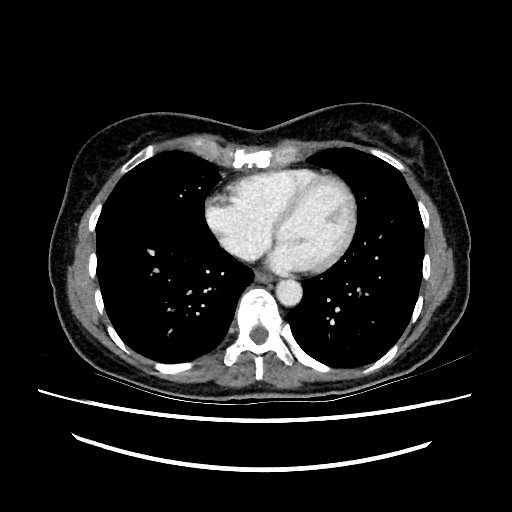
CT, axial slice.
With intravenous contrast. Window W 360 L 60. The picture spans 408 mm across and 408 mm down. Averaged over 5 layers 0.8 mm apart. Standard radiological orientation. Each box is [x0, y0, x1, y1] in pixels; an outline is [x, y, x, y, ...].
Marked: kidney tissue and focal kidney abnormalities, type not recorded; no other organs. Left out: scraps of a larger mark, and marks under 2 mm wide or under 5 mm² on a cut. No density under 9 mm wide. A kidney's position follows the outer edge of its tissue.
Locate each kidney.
The slice lies above the level of the kidneys, by about 8 cm; no kidney tissue is cut.
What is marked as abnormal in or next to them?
None.